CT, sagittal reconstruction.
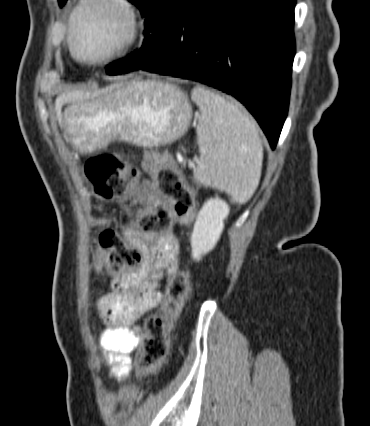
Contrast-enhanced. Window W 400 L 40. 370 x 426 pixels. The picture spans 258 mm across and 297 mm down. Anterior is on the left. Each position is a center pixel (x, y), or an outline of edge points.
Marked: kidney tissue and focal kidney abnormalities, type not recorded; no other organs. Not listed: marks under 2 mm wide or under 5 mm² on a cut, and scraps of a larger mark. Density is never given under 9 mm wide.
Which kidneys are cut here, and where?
Left kidney tissue: outline (210, 198) (222, 198) (230, 207) (230, 215) (225, 221) (223, 232) (213, 249) (200, 260) (195, 260) (192, 255) (191, 247) (192, 229) (204, 203).
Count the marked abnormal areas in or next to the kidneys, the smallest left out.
None.
The left kidney shows no marked focal abnormality here.